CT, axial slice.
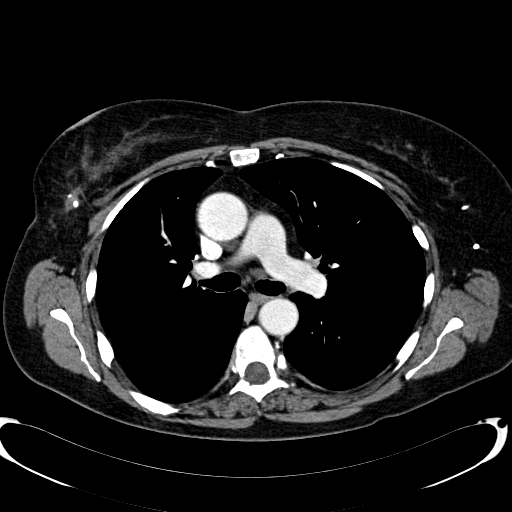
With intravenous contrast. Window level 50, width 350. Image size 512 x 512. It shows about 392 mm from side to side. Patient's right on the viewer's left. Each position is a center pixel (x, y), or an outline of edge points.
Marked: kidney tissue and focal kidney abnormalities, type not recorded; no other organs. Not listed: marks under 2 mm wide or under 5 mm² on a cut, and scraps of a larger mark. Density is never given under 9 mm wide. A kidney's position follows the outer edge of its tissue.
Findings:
No kidney is on this slice, which lies roughly 18 cm above the level of the kidneys.